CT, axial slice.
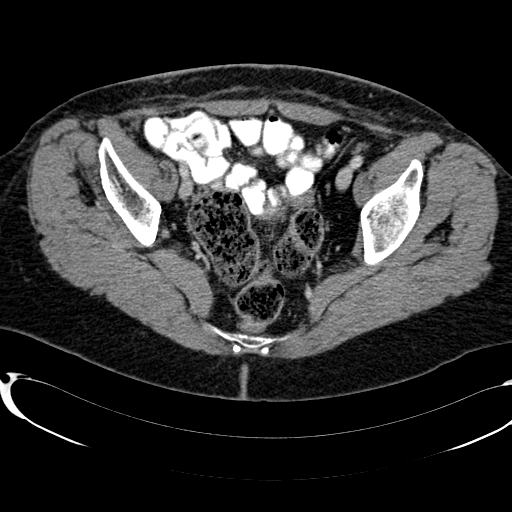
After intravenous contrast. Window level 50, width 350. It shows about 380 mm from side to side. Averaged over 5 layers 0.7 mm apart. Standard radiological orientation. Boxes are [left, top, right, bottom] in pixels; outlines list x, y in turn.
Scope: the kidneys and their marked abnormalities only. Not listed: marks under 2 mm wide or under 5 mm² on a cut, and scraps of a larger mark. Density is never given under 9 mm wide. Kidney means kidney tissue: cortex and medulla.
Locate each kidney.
No kidney is on this slice, which lies roughly 9 cm below the level of the kidneys.
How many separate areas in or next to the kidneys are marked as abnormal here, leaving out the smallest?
None.